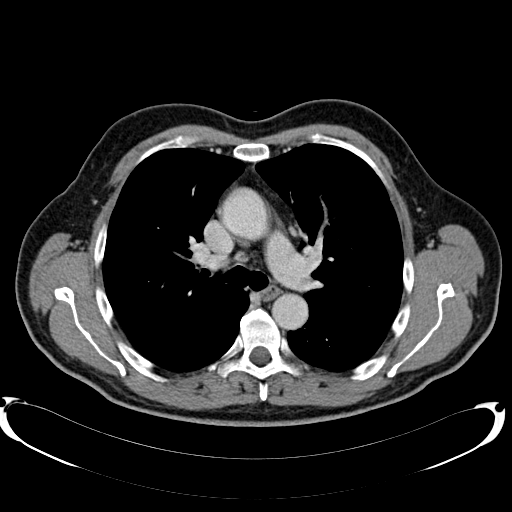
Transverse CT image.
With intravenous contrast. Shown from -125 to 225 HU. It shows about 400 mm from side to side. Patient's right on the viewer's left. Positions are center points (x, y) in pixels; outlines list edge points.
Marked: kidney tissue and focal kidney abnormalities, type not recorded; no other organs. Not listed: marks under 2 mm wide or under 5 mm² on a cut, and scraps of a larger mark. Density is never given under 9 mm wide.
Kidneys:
This slice is roughly 15 cm above the level of the kidneys and shows no kidney.